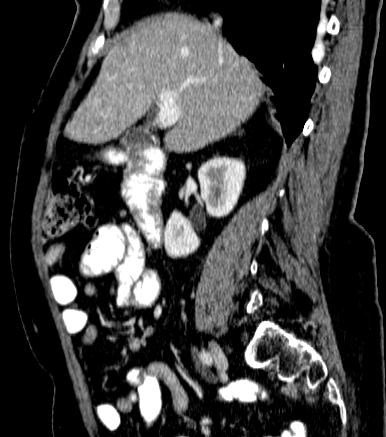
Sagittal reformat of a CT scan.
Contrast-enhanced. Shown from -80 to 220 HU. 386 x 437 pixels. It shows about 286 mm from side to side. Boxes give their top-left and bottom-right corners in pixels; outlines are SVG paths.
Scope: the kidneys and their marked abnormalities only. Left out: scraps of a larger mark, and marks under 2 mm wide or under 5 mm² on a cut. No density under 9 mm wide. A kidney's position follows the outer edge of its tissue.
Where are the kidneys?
Right kidney tissue: in two parts, outline M175 212L182 214L187 221L191 223L199 241L198 246L193 251H191L187 255H182L180 257H173L168 253L164 238L167 222Z and outline M215 154H227L229 156H234L239 160L246 170V176L242 192L240 195V200L235 205L233 210H231L228 214L224 216H210L208 214L209 212L207 210L205 199L202 196L201 185L199 180V170L201 166Z.
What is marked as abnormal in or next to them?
The right kidney shows no marked focal abnormality here.